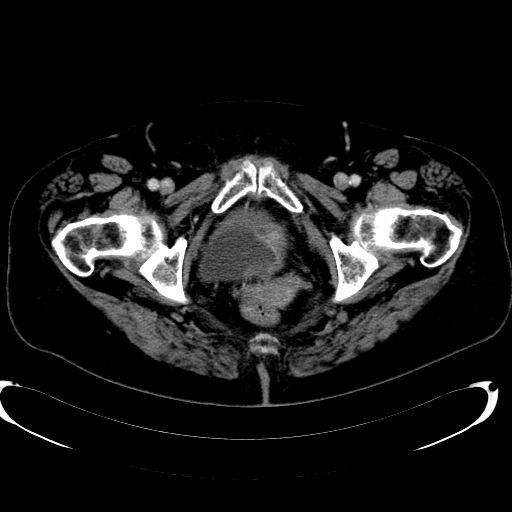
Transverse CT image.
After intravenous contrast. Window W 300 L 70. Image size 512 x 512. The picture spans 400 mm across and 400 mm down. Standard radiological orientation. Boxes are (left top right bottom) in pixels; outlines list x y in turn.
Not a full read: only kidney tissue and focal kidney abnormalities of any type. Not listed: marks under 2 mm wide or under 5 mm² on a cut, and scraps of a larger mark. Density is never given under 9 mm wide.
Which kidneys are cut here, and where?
No kidney is on this slice, which lies about 15 cm below the level of the kidneys.
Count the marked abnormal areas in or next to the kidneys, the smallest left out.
None.